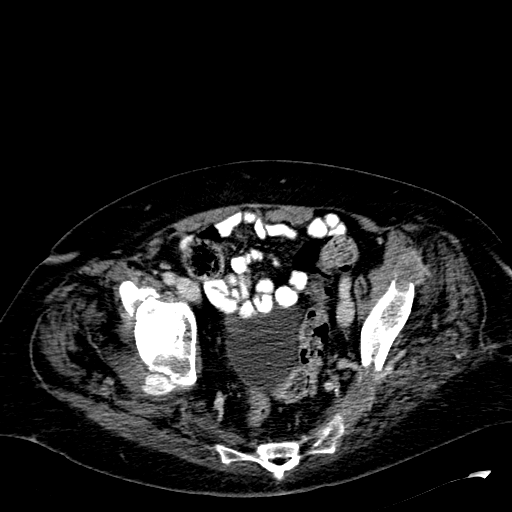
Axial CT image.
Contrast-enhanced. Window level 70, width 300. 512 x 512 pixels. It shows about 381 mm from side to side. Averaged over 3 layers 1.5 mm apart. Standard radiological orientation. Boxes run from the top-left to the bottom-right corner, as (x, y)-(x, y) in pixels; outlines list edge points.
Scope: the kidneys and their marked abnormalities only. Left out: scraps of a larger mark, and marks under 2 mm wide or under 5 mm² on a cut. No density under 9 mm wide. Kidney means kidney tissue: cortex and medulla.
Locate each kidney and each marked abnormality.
This slice is roughly 10 cm below the level of the kidneys and shows no kidney.